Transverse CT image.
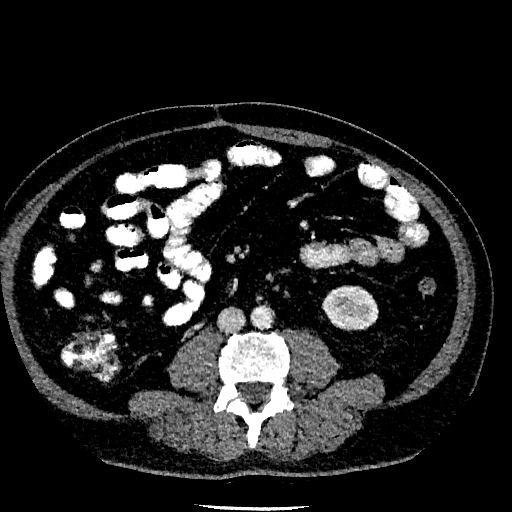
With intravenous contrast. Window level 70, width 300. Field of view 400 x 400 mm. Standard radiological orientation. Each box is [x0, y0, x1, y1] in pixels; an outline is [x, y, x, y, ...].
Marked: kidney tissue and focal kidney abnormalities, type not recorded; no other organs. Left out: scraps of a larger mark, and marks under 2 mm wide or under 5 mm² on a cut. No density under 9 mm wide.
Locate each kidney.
No right kidney on this image. Left kidney tissue: outline [341, 287, 358, 287, 368, 293, 375, 303, 377, 309, 376, 318, 372, 324, 365, 328, 347, 328, 335, 323, 327, 314, 325, 308, 327, 297, 334, 290, 337, 290, 337, 288], at the level of its lower pole.
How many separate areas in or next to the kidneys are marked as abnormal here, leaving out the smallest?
None.
No lesion is recorded in the left kidney on this cut.